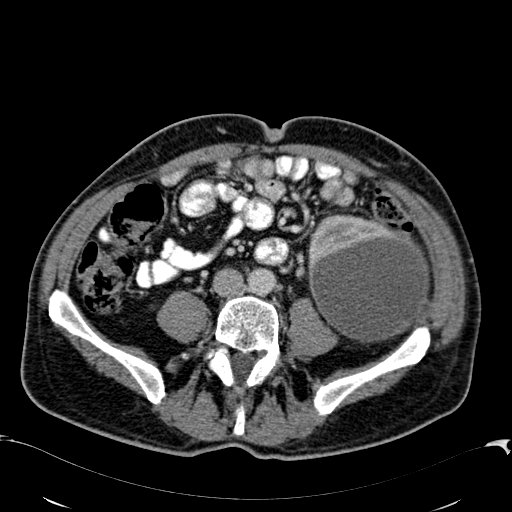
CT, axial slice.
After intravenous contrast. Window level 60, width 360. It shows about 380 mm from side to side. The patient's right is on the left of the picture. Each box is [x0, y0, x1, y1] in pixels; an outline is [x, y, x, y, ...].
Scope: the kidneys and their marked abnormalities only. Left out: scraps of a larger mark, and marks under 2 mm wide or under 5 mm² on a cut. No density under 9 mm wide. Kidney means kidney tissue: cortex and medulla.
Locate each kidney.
This cut lies at the very end of the right kidney. Left kidney tissue: outline [331, 216, 350, 217, 374, 225, 392, 234, 356, 240, 346, 246, 338, 248, 322, 256, 313, 264, 311, 268, 311, 244, 313, 234, 315, 230, 327, 218].
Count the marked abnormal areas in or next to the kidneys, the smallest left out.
One.
- The left kidney has a focal lesion of 89 x 82 mm, outline [383, 235, 395, 235, 409, 241, 417, 249, 423, 258, 428, 269, 428, 290, 424, 310, 420, 318, 408, 331, 392, 339, 384, 341, 365, 341, 343, 335, 335, 330, 329, 324, 314, 300, 310, 289, 310, 271, 313, 263, 318, 260, 321, 256, 337, 248, 345, 246, 355, 240]; mean about 20 HU, close to water in density, hypodense to the adjacent parenchyma (95 HU).